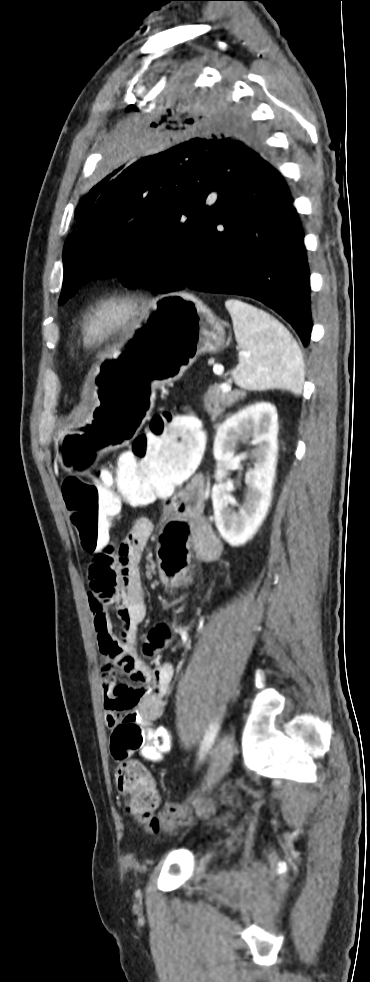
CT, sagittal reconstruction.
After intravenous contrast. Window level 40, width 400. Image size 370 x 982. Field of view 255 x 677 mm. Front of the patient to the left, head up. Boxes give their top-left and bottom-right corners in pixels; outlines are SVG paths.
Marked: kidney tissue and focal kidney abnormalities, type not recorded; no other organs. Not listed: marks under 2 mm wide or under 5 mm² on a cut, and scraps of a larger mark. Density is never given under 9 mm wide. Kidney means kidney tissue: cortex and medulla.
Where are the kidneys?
Left kidney x1=210 y1=400 x2=281 y2=548.
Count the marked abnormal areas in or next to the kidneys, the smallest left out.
None.
The left kidney shows no marked abnormality here.